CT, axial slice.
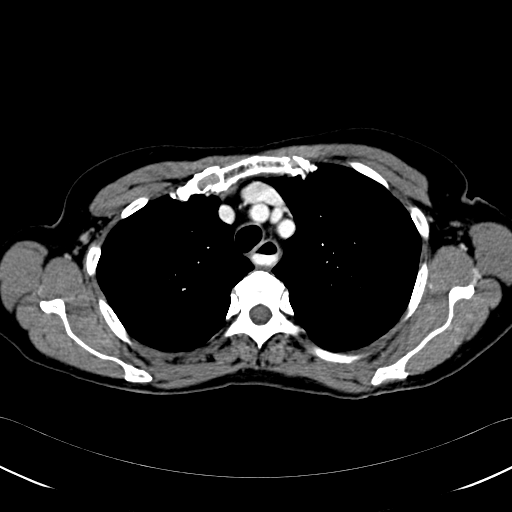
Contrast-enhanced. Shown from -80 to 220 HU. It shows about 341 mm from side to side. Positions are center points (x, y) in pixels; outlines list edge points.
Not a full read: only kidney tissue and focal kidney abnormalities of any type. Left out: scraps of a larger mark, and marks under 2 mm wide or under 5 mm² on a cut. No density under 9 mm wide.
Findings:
No kidney is on this slice, which lies roughly 18 cm above the level of the kidneys.